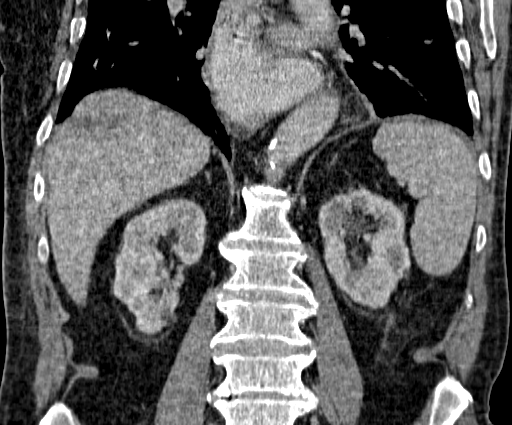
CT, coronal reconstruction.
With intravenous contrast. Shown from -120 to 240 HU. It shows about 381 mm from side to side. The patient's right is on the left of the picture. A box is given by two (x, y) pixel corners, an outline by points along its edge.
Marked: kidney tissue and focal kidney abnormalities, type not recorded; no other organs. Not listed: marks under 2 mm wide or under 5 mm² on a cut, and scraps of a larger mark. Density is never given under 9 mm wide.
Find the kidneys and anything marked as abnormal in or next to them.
Right kidney tissue: outline (169, 200) (191, 200) (200, 206) (205, 214) (204, 250) (198, 262) (190, 266) (183, 266) (178, 262) (175, 254) (176, 247) (174, 245) (179, 237) (175, 230) (169, 230) (164, 236) (157, 241) (155, 245) (155, 249) (157, 252) (155, 257) (157, 264) (157, 285) (160, 286) (162, 290) (167, 290) (169, 284) (179, 274) (183, 275) (183, 282) (178, 291) (177, 295) (179, 300) (174, 309) (174, 314) (163, 320) (168, 323) (158, 333) (145, 333) (139, 330) (136, 326) (136, 320) (132, 313) (114, 296) (115, 276) (117, 271) (116, 260) (121, 251) (122, 244) (124, 241) (124, 230) (129, 226) (128, 224) (148, 208) (151, 208) (157, 204). Left kidney tissue: outline (360, 187) (384, 196) (387, 199) (391, 200) (395, 205) (400, 206) (400, 208) (403, 210) (403, 215) (405, 218) (404, 237) (406, 240) (408, 250) (410, 252) (410, 268) (409, 272) (405, 272) (403, 274) (404, 278) (397, 285) (396, 290) (394, 290) (391, 293) (386, 306) (383, 308) (373, 308) (367, 305) (364, 306) (360, 302) (357, 302) (340, 290) (327, 268) (325, 260) (325, 247) (320, 234) (318, 214) (322, 206) (334, 196) (343, 195).
[{"finding": "focal lesion", "kidney": "right", "notes": "seen only at its margin on this cut", "location": "(161, 313)-(177, 324)"},
{"finding": "focal lesion", "kidney": "left", "notes": "only its edge is cut here", "location": "(402, 271)-(411, 277)"}]